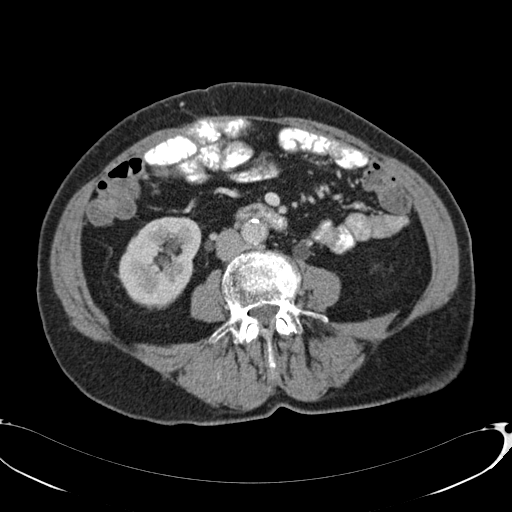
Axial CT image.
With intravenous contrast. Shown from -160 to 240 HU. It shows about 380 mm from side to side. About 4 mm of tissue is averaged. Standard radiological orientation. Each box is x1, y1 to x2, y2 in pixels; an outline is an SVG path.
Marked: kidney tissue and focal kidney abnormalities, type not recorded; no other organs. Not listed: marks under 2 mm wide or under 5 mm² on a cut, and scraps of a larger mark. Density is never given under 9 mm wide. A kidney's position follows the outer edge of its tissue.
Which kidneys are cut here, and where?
Right kidney tissue: x1=118 y1=215 x2=203 y2=308. This cut lies at the very end of the left kidney.
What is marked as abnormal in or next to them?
No focal abnormality is marked in the right kidney on this image.